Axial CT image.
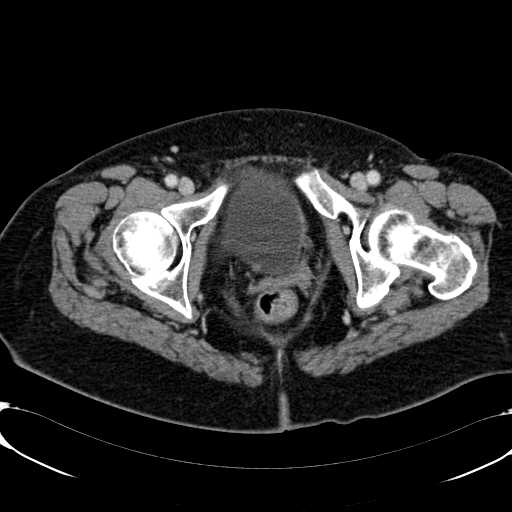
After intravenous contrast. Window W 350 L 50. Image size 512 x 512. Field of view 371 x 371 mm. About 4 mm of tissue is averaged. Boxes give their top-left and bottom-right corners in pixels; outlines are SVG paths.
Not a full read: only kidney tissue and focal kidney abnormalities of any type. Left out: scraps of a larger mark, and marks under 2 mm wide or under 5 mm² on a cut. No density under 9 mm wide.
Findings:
This slice is about 17 cm below the level of the kidneys and shows no kidney.